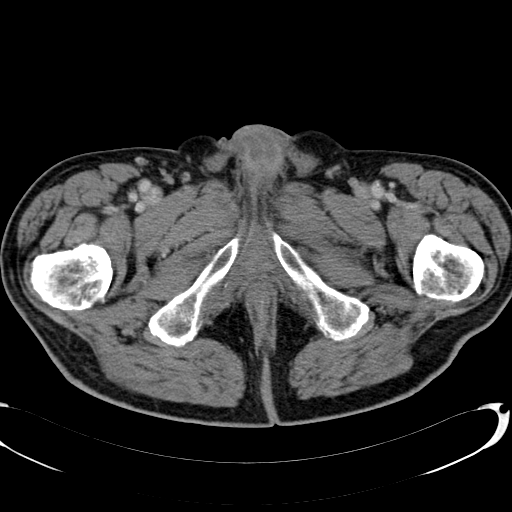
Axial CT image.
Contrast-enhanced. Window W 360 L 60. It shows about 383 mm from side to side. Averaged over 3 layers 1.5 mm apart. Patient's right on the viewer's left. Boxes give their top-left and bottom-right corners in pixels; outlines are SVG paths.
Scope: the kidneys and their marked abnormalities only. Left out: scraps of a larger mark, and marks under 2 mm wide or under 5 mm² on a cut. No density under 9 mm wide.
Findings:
The slice lies below the level of the kidneys, by roughly 15 cm; no kidney tissue is cut.